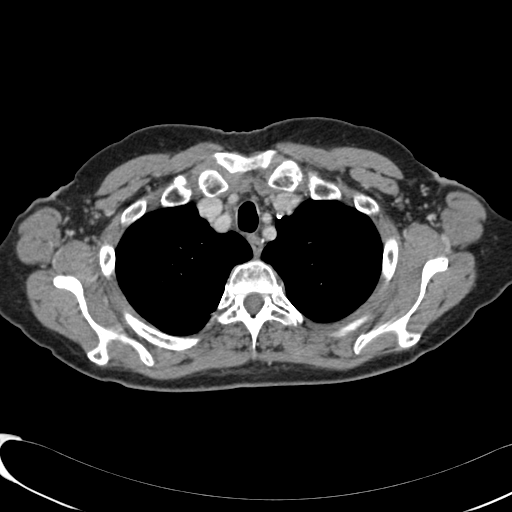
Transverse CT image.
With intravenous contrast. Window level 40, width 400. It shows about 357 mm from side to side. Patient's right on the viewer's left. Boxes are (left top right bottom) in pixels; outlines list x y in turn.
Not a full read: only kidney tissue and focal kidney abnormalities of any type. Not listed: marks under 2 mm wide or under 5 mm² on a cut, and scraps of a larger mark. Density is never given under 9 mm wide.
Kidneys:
The slice lies above the level of the kidneys, by roughly 23 cm; no kidney tissue is cut.